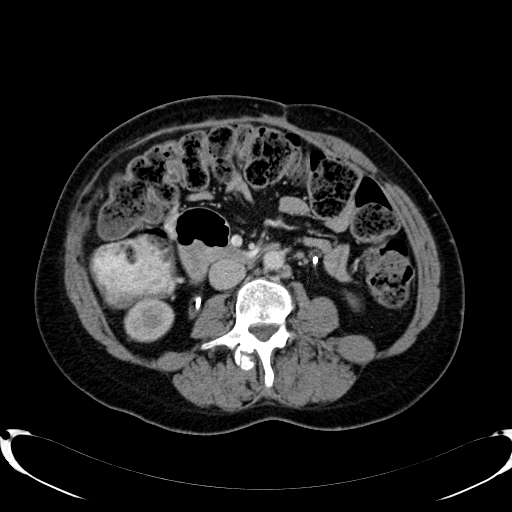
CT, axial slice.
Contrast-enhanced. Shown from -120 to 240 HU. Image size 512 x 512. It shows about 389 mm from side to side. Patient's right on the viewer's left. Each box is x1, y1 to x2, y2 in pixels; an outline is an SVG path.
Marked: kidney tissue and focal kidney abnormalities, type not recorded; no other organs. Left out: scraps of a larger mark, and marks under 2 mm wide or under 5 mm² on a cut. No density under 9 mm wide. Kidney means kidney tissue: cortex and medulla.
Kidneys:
The right renal parenchyma is at x1=124 y1=297 x2=175 y2=342, cut through its lower pole. The left renal parenchyma is at x1=345 y1=293 x2=361 y2=311.
No focal abnormality is recorded in either kidney on this cut.